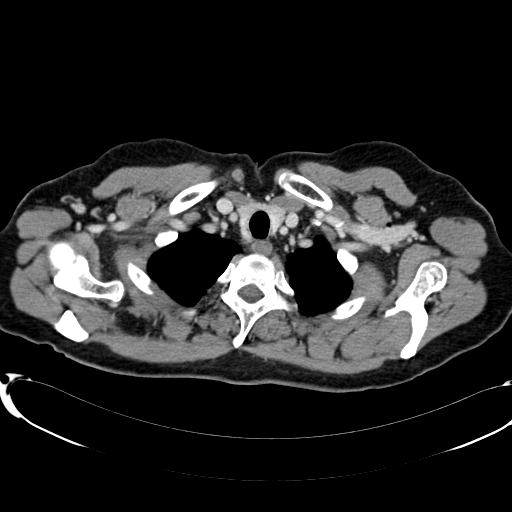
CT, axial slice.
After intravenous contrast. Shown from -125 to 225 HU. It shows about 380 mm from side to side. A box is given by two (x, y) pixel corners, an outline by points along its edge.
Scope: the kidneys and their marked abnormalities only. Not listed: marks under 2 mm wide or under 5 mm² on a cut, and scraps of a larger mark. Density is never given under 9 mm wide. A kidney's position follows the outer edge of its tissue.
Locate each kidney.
The slice lies above the level of the kidneys, by roughly 28 cm; no kidney tissue is cut.
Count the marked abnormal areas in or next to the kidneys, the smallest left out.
None.